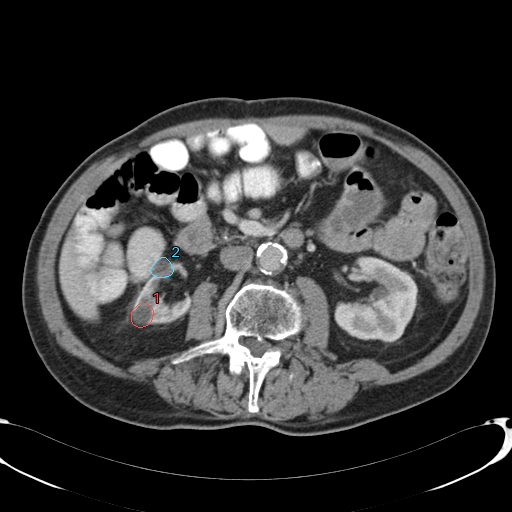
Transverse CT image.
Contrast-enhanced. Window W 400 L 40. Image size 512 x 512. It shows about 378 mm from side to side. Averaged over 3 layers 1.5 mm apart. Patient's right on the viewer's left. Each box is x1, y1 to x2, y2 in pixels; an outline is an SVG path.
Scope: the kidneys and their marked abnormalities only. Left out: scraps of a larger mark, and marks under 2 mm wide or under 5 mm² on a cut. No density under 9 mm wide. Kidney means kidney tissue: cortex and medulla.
Right kidney tissue: in two parts, outline M153 274L158 276L168 275L157 293L158 297L166 305H174L185 297H189L191 299L189 308L181 317L165 323H150L152 311L148 306L140 305L134 309L136 300Z and x1=168 y1=261 x2=184 y2=276. Left kidney tissue: x1=333 y1=255 x2=420 y2=345, at the level of its middle third.
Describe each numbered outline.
1. The right kidney has a focal abnormality of 17 mm, posterolateral part, about 10 HU inside, near water density.
2. 15 mm focal abnormality of the right kidney, anterior part, attenuation near 15 HU, lower than the kidney tissue beside it (about 55 HU).